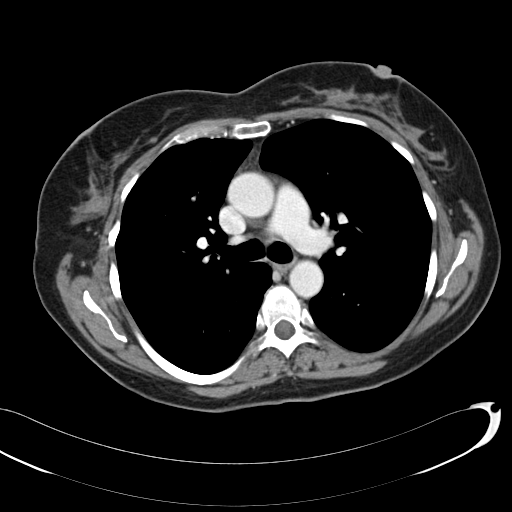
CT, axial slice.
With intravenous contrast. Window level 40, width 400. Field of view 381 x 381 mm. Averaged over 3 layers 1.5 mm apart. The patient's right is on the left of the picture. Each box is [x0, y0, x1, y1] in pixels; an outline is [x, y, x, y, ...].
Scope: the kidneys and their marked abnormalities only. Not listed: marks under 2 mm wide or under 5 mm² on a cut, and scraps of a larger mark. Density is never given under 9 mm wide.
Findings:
This slice is about 17 cm above the level of the kidneys and shows no kidney.